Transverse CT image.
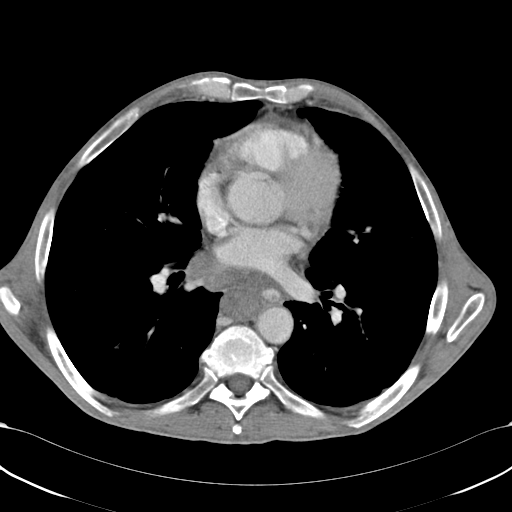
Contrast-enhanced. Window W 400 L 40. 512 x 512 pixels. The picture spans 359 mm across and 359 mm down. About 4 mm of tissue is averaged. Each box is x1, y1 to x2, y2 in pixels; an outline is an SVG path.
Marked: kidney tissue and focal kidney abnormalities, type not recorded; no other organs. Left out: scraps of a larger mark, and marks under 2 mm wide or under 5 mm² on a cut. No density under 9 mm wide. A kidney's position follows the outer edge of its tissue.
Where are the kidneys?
The slice lies above the level of the kidney, by about 15 cm; no kidney tissue is cut.
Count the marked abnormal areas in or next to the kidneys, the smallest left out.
None.